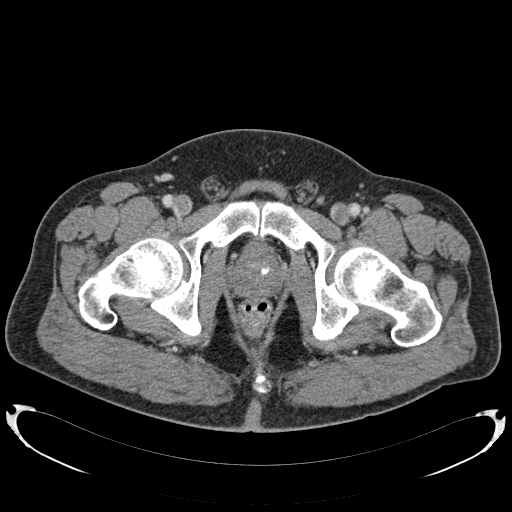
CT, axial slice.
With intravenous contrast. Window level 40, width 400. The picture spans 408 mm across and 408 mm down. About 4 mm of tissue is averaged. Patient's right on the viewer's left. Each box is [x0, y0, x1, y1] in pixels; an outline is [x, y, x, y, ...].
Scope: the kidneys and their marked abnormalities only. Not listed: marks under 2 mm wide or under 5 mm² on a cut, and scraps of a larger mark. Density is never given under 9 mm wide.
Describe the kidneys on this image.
The slice lies below the level of the kidneys, by about 16 cm; no kidney tissue is cut.